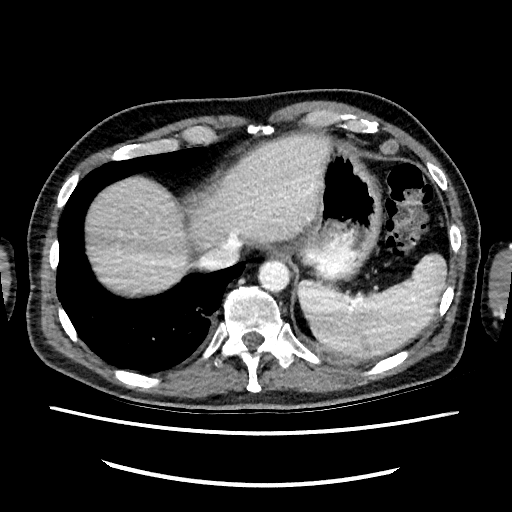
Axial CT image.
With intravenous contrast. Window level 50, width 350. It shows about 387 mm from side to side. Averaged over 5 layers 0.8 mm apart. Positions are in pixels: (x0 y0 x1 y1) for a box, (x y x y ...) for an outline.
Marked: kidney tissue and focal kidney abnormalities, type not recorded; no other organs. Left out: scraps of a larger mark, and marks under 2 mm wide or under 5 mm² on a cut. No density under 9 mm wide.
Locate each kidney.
No kidney is on this slice, which lies roughly 4 cm above the level of the kidney.
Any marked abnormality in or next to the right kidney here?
No.
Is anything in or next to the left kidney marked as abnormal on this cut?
No.